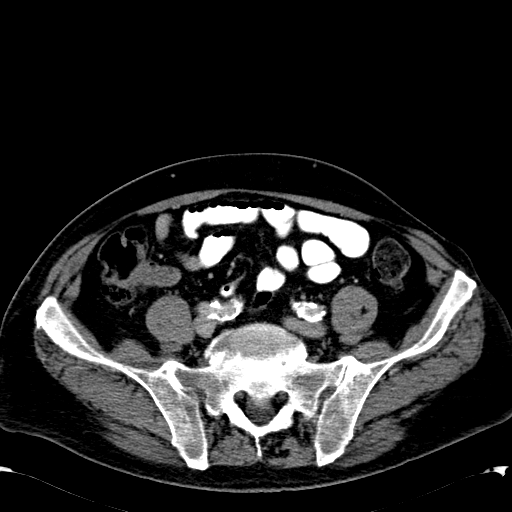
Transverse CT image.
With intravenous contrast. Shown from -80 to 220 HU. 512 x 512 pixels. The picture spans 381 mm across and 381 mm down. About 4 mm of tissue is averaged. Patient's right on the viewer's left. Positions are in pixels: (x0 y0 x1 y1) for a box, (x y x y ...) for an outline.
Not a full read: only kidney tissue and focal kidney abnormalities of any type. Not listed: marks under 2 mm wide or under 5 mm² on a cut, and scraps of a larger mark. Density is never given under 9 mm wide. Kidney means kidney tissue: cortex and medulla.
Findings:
The slice lies below the level of the kidneys, by about 8 cm; no kidney tissue is cut.